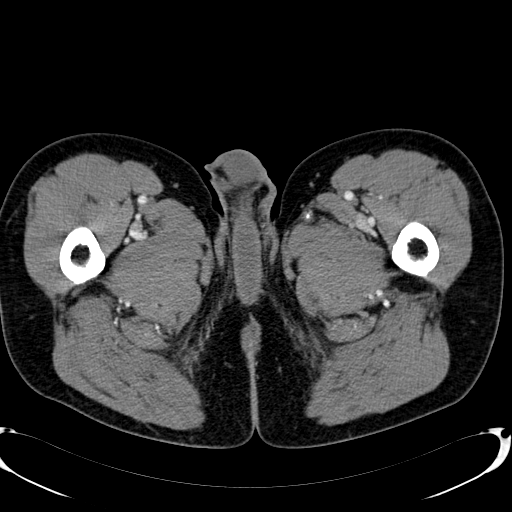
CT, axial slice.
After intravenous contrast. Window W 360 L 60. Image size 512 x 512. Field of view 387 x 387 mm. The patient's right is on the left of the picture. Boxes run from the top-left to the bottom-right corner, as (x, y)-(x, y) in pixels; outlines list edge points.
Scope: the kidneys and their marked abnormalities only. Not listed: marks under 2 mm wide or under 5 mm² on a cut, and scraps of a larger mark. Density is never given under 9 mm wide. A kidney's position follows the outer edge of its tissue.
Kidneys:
No kidney is on this slice, which lies about 31 cm below the level of the kidney.